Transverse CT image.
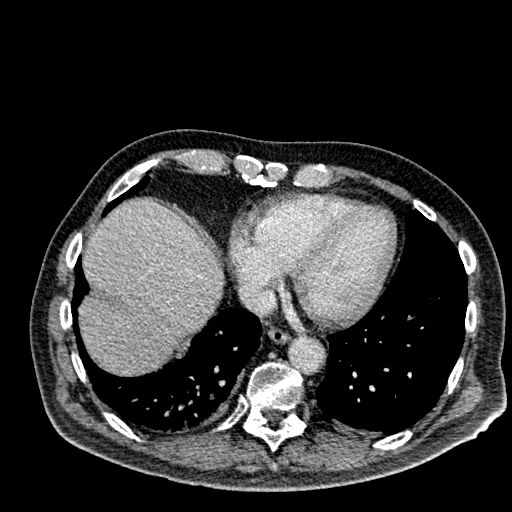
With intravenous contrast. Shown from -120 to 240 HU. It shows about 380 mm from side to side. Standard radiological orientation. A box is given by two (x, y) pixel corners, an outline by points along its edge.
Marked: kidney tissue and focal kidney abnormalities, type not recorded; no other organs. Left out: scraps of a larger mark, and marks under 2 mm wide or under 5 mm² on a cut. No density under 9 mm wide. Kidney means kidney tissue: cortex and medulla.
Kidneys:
This slice is roughly 8 cm above the level of the kidney and shows no kidney.